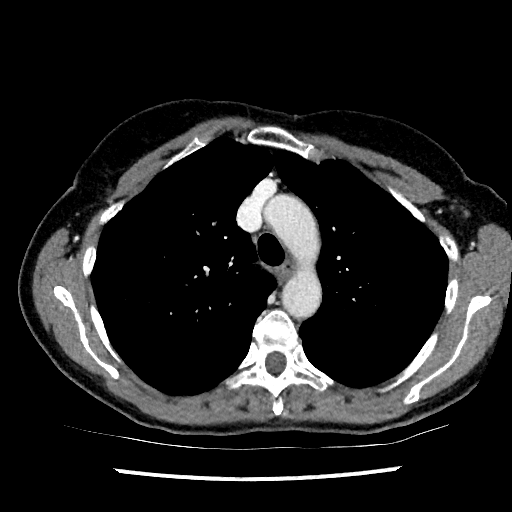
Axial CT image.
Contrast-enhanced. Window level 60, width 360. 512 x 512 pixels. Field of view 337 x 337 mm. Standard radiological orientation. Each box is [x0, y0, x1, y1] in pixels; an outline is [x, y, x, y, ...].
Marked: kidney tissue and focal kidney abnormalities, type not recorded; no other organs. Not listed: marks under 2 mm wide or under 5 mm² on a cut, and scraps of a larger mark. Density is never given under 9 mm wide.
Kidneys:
This slice is about 20 cm above the level of the kidneys and shows no kidney.